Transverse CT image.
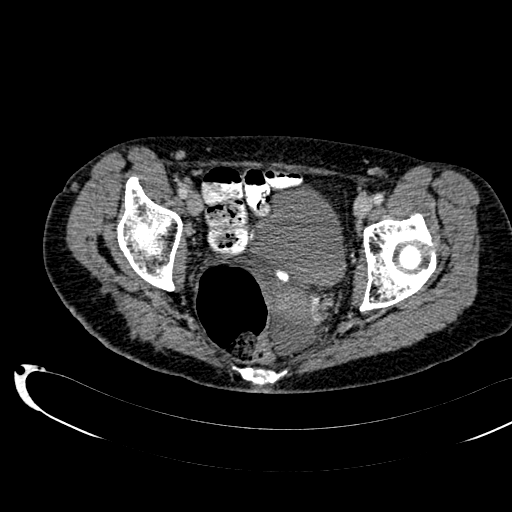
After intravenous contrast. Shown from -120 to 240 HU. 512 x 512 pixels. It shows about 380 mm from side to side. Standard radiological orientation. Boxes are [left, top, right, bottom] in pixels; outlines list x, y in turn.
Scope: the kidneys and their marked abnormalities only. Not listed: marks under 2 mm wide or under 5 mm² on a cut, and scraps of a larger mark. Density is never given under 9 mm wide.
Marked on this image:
No kidney is on this slice, which lies roughly 18 cm below the level of the kidneys.